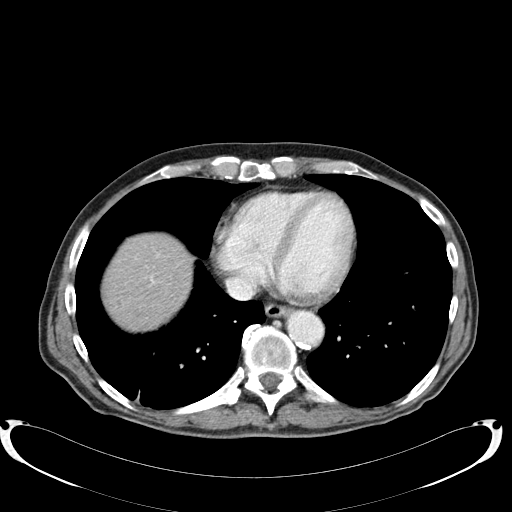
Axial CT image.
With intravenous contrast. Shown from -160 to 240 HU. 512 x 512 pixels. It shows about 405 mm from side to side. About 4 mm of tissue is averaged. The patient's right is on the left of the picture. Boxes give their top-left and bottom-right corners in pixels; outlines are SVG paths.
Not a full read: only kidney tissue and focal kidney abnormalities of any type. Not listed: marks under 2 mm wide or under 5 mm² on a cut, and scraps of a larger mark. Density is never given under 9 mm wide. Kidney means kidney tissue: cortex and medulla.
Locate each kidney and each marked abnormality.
The slice lies above the level of the kidney, by roughly 10 cm; no kidney tissue is cut.